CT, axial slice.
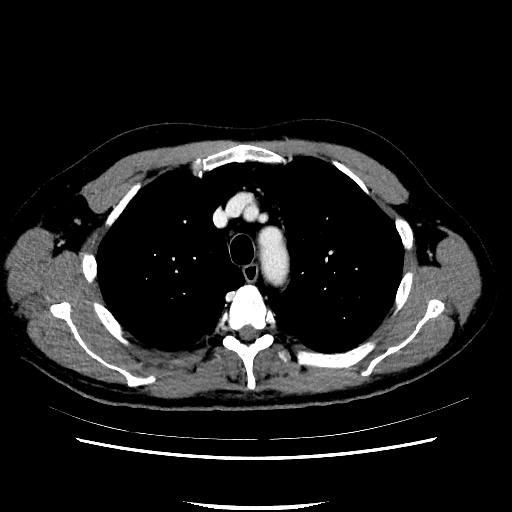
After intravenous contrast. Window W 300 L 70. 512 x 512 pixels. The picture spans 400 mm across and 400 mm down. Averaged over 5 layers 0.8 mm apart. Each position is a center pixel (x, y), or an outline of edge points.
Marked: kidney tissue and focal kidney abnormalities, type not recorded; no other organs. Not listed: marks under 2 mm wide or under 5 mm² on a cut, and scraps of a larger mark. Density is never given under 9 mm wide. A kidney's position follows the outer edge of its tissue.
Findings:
This slice is roughly 21 cm above the level of the kidneys and shows no kidney.